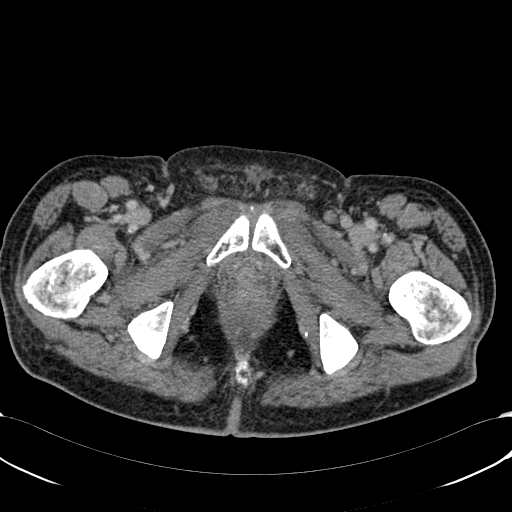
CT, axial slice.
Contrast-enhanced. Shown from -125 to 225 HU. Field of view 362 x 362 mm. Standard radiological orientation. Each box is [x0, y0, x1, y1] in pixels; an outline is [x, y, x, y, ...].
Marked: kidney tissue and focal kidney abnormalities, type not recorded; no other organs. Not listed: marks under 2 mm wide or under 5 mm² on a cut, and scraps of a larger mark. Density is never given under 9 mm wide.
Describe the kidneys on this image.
No kidney is on this slice, which lies roughly 20 cm below the level of the kidneys.